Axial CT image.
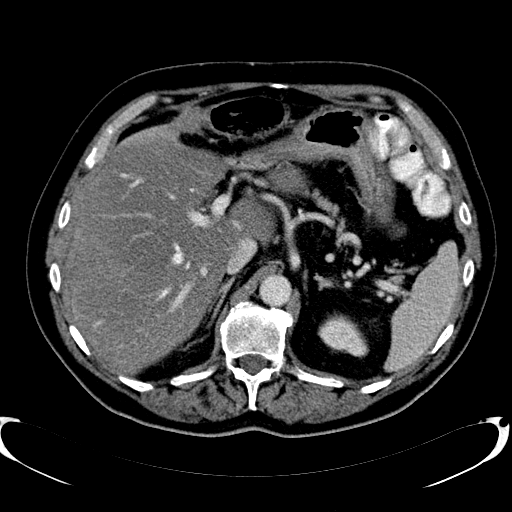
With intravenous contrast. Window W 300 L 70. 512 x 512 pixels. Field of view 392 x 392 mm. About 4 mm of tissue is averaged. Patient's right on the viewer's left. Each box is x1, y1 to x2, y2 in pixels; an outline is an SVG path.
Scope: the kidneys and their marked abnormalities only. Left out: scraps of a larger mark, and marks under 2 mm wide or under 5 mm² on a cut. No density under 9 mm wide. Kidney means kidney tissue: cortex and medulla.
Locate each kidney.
No right kidney on this image. Left kidney x1=317 y1=313 x2=370 y2=359, cut through its upper pole.
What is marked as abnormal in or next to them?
No abnormality is recorded in the left kidney on this cut.